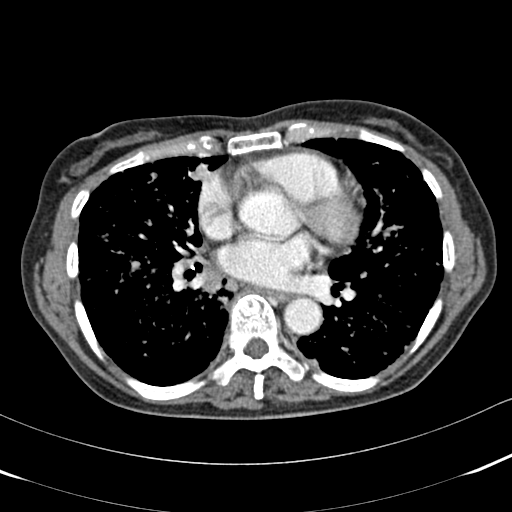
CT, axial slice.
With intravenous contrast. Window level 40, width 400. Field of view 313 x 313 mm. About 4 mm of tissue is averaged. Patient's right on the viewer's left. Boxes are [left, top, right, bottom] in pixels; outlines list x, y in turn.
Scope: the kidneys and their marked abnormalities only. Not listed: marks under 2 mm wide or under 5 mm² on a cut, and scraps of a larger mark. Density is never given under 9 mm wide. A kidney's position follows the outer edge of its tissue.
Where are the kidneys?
This slice is roughly 9 cm above the level of the kidneys and shows no kidney.
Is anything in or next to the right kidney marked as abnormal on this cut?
No.
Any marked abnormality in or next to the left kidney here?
No.